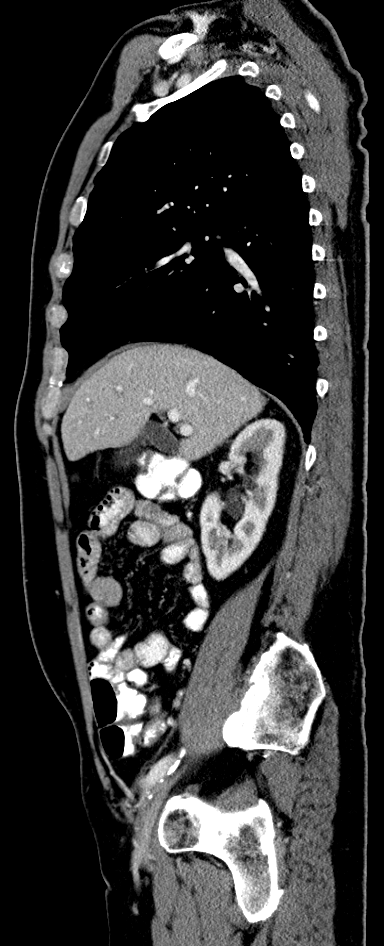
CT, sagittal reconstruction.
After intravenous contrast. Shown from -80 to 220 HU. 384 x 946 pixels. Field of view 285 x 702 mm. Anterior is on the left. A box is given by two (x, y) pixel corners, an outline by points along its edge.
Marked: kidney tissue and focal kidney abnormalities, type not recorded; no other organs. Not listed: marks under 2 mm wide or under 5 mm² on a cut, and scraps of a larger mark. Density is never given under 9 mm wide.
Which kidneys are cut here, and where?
Right kidney tissue: (197, 417)-(287, 581).
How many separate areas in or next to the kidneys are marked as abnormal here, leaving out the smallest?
None.
No lesion is recorded in the right kidney on this cut.